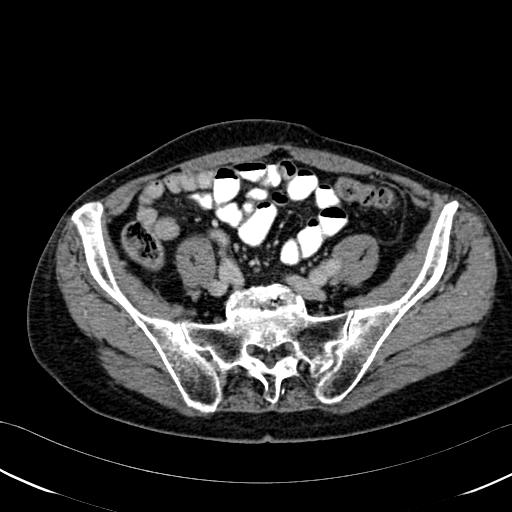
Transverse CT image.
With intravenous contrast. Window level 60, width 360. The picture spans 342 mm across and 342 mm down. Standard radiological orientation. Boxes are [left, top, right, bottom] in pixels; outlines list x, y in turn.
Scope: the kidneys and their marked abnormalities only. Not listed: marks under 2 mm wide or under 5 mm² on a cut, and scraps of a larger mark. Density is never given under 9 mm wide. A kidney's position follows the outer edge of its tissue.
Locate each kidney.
No kidney is on this slice, which lies about 6 cm below the level of the kidneys.
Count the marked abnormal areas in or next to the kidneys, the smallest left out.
None.